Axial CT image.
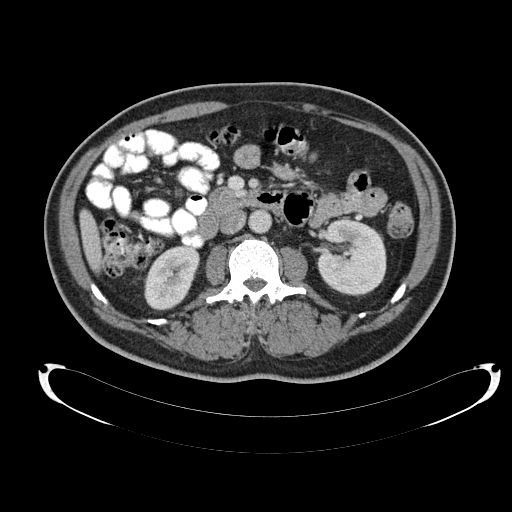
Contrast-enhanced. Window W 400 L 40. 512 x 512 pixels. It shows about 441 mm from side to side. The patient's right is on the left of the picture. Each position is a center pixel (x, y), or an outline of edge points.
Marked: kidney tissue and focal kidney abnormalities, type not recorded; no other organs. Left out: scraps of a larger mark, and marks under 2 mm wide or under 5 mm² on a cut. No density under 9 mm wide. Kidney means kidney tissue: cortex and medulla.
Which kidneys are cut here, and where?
Right kidney tissue: outline (174, 247) (186, 247) (189, 250) (194, 250) (199, 254) (199, 265) (197, 266) (193, 281) (190, 284) (187, 294) (182, 299) (181, 302) (174, 305) (172, 308) (165, 310) (156, 309) (151, 307) (146, 300) (145, 286) (147, 275) (149, 274) (154, 262) (160, 255), at the level of its lower pole. Left kidney tissue: outline (340, 219) (347, 219) (349, 221) (365, 224) (369, 226) (371, 229) (375, 230) (383, 240) (385, 253) (387, 255) (387, 268) (382, 282) (375, 289) (367, 294) (351, 295) (340, 293) (339, 291) (329, 286) (324, 281) (323, 277) (320, 275) (318, 268) (318, 259) (323, 251) (330, 251) (334, 254) (341, 255) (342, 257) (348, 260) (351, 258) (351, 254) (349, 253) (349, 250) (351, 249) (351, 245) (346, 241) (336, 243) (335, 241) (330, 239) (329, 233) (327, 232) (332, 223); the slice crosses its interpolar region.
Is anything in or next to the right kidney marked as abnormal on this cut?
No. The right kidney shows no marked lesion here.
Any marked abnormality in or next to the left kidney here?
No. No focal abnormality is marked in the left kidney on this image.